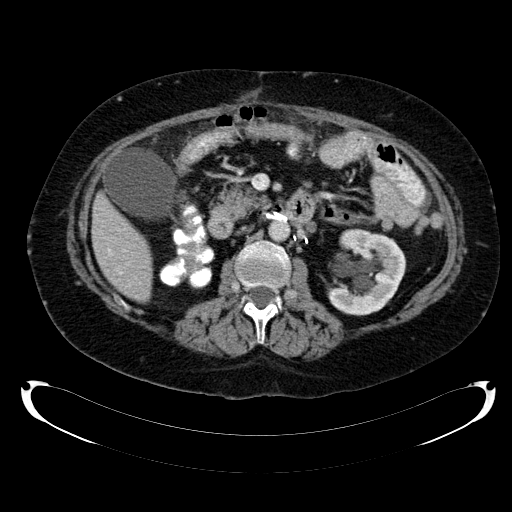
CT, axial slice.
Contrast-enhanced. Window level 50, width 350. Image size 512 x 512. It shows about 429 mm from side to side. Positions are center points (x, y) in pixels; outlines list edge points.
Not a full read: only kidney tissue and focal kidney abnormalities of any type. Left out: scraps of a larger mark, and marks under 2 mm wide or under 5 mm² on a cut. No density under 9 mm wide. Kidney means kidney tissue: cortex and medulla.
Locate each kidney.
The right kidney is absent. Left kidney tissue: outline (347, 230) (364, 230) (365, 232) (369, 232) (372, 234) (387, 236) (388, 238) (394, 240) (396, 244) (400, 247) (406, 259) (405, 274) (403, 275) (399, 286) (397, 287) (393, 300) (391, 298) (382, 309) (368, 315) (354, 315) (344, 313) (343, 311) (335, 308) (328, 297) (329, 289) (338, 288) (346, 288) (352, 294) (357, 296) (362, 296) (367, 294) (376, 284) (376, 274) (383, 269) (380, 256) (373, 249) (344, 248) (341, 246) (341, 236); the slice crosses its interpolar region.
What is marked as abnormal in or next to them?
Marked area at the sinus of the left kidney, outline (334, 255) (340, 256) (344, 259) (345, 263) (353, 259) (360, 260) (367, 259) (371, 260) (372, 263) (375, 263) (374, 270) (367, 275) (368, 276) (367, 281) (369, 284) (366, 290) (359, 291) (354, 285) (355, 283) (352, 278) (346, 275) (344, 277) (341, 277) (337, 274) (335, 270) (335, 264) (333, 261); possibly part of the collecting system rather than a lesion; mean about 5 HU, darker than the nearby kidney tissue (about 90 HU).